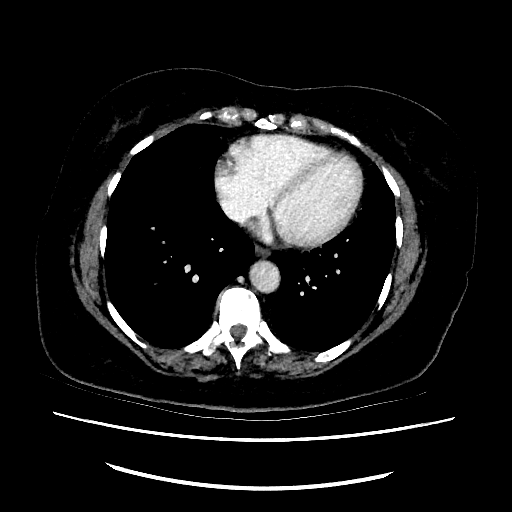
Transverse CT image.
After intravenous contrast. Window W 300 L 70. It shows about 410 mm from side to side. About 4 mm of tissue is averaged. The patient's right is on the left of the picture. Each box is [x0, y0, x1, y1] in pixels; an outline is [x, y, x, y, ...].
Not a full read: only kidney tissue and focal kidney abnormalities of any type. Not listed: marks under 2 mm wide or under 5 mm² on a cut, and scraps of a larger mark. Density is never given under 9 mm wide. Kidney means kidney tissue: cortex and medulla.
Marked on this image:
No kidney is on this slice, which lies about 8 cm above the level of the kidneys.